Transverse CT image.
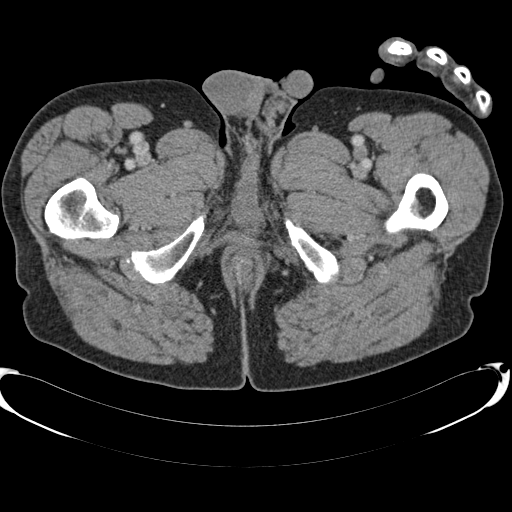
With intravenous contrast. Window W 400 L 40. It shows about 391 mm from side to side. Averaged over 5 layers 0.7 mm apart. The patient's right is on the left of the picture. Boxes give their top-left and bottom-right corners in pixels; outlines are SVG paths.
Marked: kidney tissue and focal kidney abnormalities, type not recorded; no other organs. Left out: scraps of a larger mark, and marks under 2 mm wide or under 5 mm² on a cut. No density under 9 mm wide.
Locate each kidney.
No kidney is on this slice, which lies roughly 24 cm below the level of the kidneys.
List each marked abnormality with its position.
None.